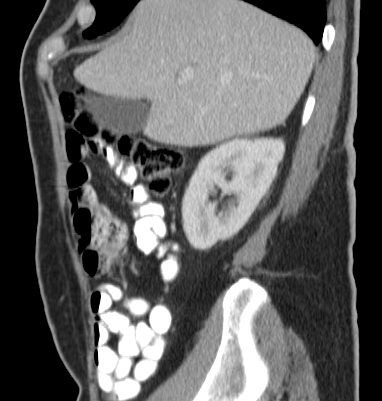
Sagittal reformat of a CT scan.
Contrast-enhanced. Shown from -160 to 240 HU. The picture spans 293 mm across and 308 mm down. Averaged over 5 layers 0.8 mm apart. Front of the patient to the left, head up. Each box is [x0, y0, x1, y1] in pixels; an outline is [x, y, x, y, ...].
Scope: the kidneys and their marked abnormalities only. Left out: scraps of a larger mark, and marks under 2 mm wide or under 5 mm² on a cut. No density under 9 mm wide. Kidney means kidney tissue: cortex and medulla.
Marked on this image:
Right kidney tissue: [180, 136, 286, 252].
No focal abnormality is marked in the right kidney on this image.